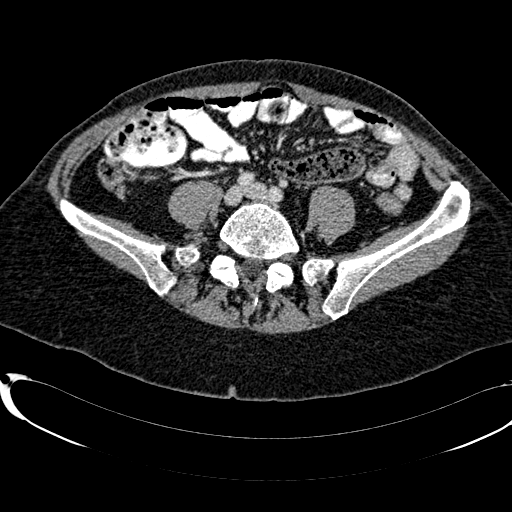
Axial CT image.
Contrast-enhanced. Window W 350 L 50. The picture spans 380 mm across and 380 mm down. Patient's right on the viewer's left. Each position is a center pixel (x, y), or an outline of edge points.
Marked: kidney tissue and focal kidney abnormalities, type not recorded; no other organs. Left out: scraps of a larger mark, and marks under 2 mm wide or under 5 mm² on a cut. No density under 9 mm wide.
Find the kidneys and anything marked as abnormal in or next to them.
No kidney is on this slice, which lies less than 3 cm below the level of the kidneys.